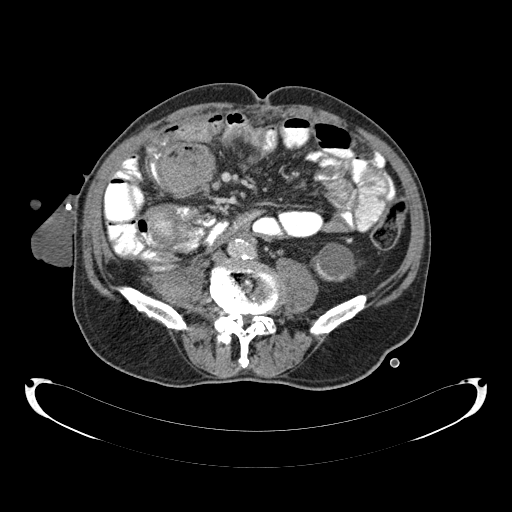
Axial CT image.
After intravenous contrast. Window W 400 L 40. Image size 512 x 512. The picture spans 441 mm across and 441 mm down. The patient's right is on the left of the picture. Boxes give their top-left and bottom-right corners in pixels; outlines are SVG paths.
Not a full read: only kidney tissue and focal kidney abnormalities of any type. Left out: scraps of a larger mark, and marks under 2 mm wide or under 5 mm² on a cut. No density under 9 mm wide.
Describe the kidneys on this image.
No right kidney on this image. Left kidney tissue: outline M317 252H319L318 258L320 268L326 274L335 278H340L343 276L349 277V279L340 283H329L323 281L318 276L315 270L311 267V259Z, at the level of its lower pole.
3.5 x 2.9 cm focal lesion of the left kidney, outline M332 243L340 244L351 251L352 262L355 272L351 277L344 276L341 278H334L328 276L320 269L318 259L319 252L322 248Z; mean about 20 HU.